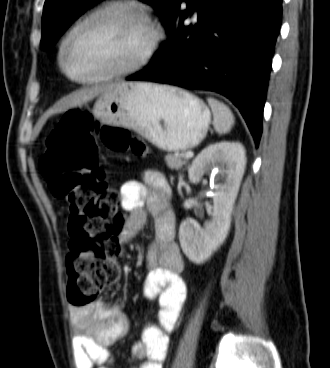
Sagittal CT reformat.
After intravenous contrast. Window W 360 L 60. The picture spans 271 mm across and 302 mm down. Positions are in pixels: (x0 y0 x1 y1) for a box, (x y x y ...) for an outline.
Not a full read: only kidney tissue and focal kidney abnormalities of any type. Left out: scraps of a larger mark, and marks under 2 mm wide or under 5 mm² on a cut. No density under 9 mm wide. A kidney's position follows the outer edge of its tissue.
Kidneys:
The left renal parenchyma is at (177 140 248 265).
No lesion is recorded in the left kidney on this cut.